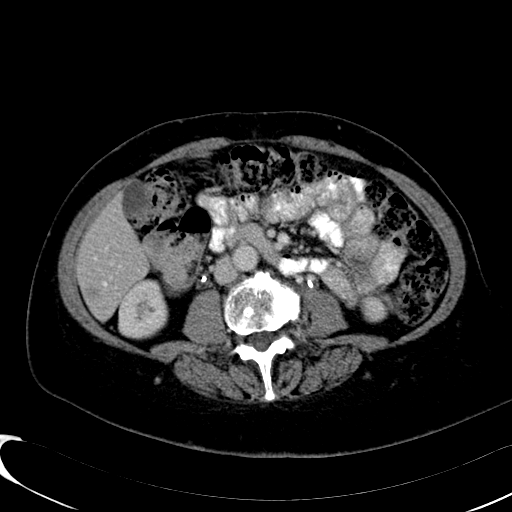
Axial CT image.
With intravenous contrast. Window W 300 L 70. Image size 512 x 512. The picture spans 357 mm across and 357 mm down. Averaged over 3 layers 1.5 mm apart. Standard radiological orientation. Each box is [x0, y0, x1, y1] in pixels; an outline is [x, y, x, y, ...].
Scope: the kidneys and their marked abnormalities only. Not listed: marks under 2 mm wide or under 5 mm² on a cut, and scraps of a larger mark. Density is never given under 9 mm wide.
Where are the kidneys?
The right renal parenchyma is at [117, 279, 170, 340]; the slice crosses its lower pole. Left kidney [359, 295, 389, 325], at the level of its lower pole.
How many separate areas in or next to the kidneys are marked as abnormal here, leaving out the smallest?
None.
No focal abnormality is marked in either kidney on this image.